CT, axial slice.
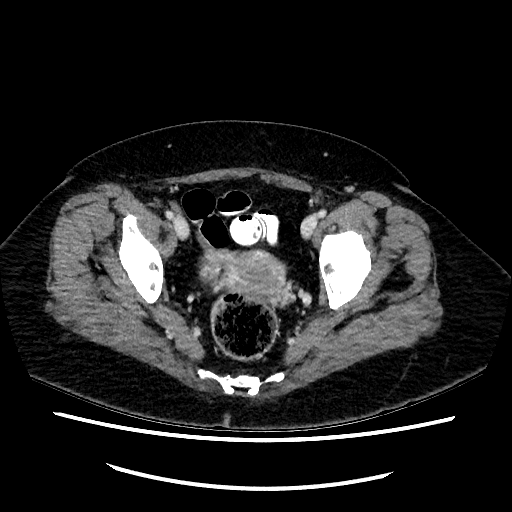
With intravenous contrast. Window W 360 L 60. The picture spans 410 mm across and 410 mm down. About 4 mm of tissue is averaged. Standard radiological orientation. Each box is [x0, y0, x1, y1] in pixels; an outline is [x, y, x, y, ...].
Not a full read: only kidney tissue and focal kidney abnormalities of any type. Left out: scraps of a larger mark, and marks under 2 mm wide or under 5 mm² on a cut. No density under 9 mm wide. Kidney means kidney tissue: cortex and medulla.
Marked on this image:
The slice lies below the level of the kidneys, by roughly 10 cm; no kidney tissue is cut.